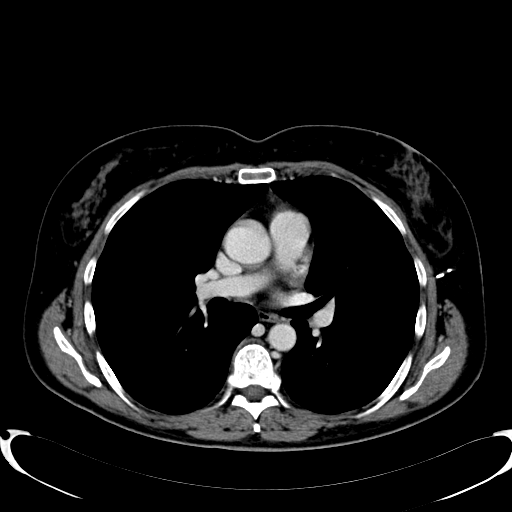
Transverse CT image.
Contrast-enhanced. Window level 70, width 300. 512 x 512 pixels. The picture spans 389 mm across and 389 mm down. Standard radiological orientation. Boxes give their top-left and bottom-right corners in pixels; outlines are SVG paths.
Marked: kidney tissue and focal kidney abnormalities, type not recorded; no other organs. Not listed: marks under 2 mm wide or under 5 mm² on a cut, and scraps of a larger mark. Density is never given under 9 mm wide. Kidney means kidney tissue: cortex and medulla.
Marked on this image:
This slice is roughly 13 cm above the level of the kidneys and shows no kidney.